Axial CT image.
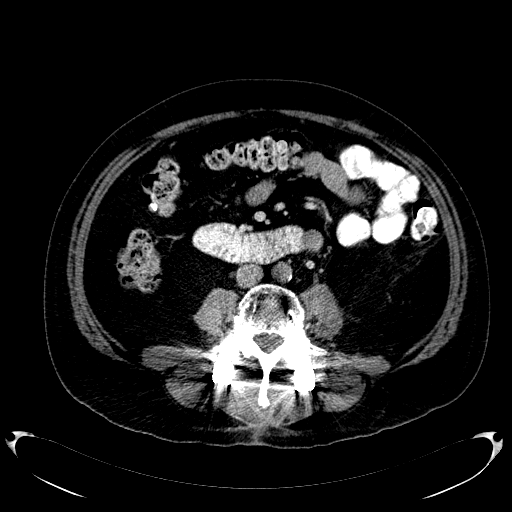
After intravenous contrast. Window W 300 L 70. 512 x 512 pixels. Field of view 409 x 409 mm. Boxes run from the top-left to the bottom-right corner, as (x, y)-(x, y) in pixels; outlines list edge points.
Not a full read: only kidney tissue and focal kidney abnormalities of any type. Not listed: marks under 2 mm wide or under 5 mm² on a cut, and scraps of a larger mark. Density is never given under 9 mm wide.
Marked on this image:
This slice is less than 3 cm below the level of the kidneys and shows no kidney.